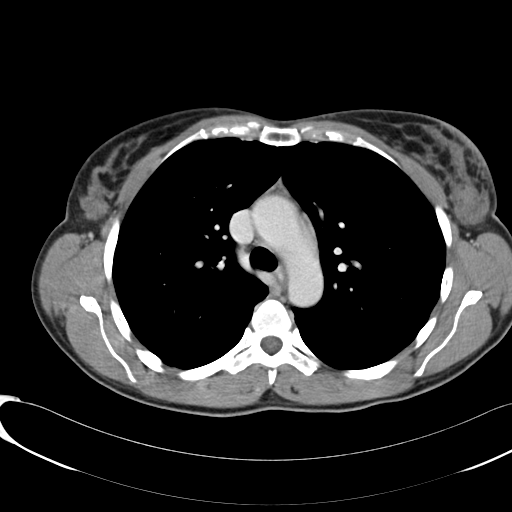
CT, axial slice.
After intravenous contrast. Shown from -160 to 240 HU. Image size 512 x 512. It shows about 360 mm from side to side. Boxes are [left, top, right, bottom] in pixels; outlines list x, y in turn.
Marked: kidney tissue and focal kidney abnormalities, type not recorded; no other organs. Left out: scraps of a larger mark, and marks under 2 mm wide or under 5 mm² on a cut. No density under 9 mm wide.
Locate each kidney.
No kidney is on this slice, which lies about 15 cm above the level of the kidneys.
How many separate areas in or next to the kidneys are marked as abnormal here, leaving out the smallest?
None.